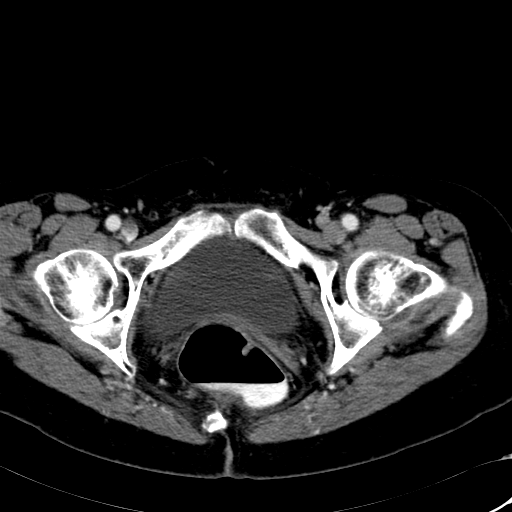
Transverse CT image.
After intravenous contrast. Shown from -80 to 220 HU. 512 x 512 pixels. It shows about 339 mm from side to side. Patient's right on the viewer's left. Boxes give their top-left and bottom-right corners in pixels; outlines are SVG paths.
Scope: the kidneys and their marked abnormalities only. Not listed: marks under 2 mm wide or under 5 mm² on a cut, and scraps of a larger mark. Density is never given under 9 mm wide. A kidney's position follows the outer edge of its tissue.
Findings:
No kidney is on this slice, which lies about 18 cm below the level of the kidney.